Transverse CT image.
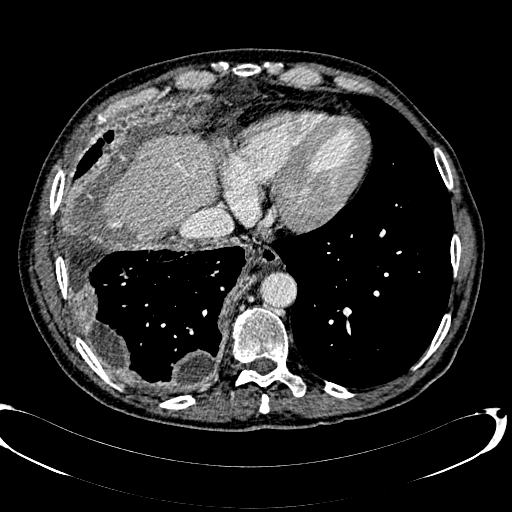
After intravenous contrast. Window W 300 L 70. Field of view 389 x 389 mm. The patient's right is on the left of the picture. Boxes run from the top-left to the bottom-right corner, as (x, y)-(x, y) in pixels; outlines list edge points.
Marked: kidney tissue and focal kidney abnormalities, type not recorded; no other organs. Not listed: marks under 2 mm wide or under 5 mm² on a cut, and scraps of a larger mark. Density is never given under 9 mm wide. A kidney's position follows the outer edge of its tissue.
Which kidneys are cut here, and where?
This slice is roughly 6 cm above the level of the kidney and shows no kidney.
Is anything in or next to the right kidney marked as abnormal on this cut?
No.
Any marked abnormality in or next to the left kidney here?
No.